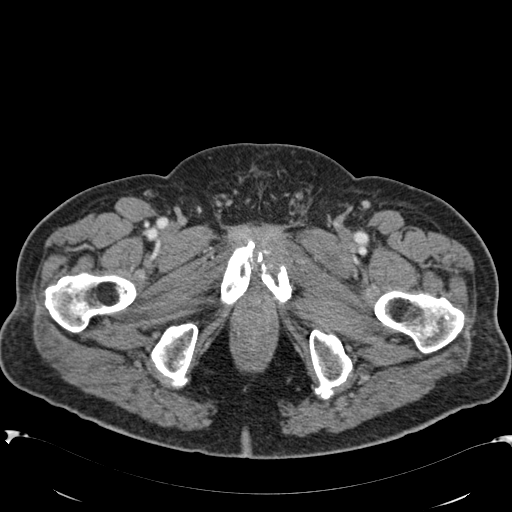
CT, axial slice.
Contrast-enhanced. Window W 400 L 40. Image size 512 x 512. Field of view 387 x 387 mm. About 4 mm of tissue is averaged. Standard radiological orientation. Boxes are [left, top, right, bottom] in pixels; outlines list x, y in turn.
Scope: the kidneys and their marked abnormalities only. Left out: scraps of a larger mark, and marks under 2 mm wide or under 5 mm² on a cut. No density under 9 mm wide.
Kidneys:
This slice is about 21 cm below the level of the kidneys and shows no kidney.